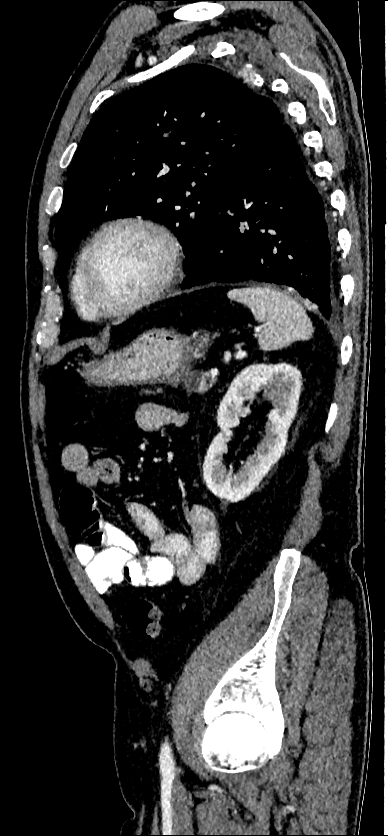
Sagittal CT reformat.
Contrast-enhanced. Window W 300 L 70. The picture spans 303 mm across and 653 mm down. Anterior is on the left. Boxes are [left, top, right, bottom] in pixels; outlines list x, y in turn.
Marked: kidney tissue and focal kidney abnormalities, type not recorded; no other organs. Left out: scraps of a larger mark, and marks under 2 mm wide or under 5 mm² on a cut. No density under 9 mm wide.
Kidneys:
Left kidney tissue: [200, 361, 304, 505].
The left kidney shows no marked focal lesion here.